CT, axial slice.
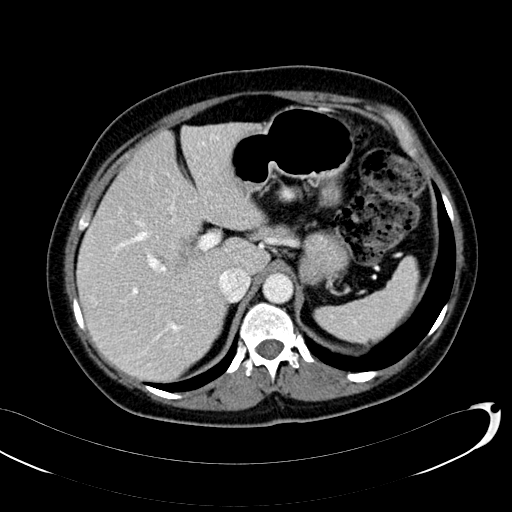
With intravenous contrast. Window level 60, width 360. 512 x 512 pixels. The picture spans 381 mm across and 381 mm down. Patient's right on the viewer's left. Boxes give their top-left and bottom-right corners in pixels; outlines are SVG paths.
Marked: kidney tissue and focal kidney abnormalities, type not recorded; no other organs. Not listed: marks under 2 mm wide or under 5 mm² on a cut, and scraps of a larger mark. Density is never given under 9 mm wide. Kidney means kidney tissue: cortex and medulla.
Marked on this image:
No kidney is on this slice, which lies less than 3 cm above the level of the kidneys.